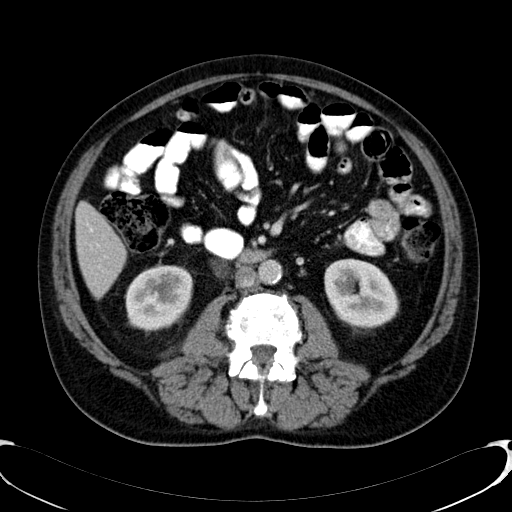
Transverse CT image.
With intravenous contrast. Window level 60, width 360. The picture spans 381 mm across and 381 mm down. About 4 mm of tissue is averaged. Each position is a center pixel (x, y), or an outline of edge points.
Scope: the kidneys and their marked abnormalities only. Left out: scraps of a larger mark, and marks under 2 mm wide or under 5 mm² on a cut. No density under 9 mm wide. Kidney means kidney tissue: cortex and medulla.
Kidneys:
Right kidney tissue: outline (157, 266) (183, 267) (191, 275) (191, 300) (189, 301) (187, 309) (184, 311) (184, 313) (181, 315) (181, 317) (176, 323) (170, 325) (169, 327) (156, 329) (155, 331) (146, 331) (145, 329) (134, 327) (130, 323) (128, 310) (126, 309) (126, 292) (128, 291) (130, 284) (136, 279) (138, 275) (143, 273) (145, 270) (152, 269) (153, 267); the slice crosses its lower pole. Left kidney tissue: outline (350, 258) (362, 262) (371, 263) (372, 265) (378, 267) (390, 281) (392, 287) (395, 290) (396, 296) (398, 297) (399, 306) (398, 312) (387, 323) (372, 328) (355, 327) (354, 325) (348, 324) (346, 321) (340, 318) (336, 311) (333, 309) (331, 302) (329, 301) (327, 294) (325, 293) (325, 271) (331, 263), at the level of its lower pole.
No focal abnormality is marked in either kidney on this image.